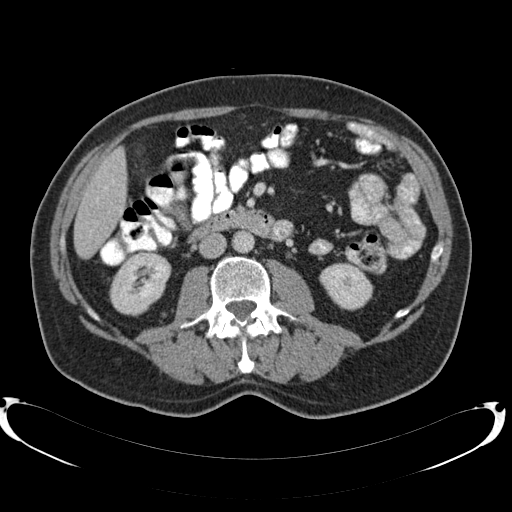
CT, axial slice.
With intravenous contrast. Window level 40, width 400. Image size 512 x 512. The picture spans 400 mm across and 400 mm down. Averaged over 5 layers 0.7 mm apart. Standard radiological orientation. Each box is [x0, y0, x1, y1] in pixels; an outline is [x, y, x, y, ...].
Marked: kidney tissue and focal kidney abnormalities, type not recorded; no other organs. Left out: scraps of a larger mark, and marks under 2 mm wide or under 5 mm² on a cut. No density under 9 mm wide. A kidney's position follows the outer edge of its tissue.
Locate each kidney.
Right kidney tissue: outline [145, 252, 153, 252, 153, 254, 159, 254, 161, 257, 163, 257, 170, 265, 171, 273, 169, 278, 166, 280, 164, 291, 160, 298, 158, 298, 152, 305, 148, 307, 146, 311, 142, 312, 141, 314, 127, 314, 126, 312, 120, 311, 118, 308, 114, 306, 113, 301, 111, 300, 111, 287, 113, 286, 116, 274, 123, 267, 123, 265, 130, 259, 131, 256, 139, 255]; the slice crosses its lower pole. Left kidney tissue: outline [334, 264, 349, 264, 365, 274, 371, 285, 371, 297, 363, 306, 349, 310, 339, 306, 329, 296, 320, 281, 320, 275, 326, 268]; the slice crosses its lower pole.
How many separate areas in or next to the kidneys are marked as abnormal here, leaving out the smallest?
None.
No lesion is recorded in either kidney on this cut.